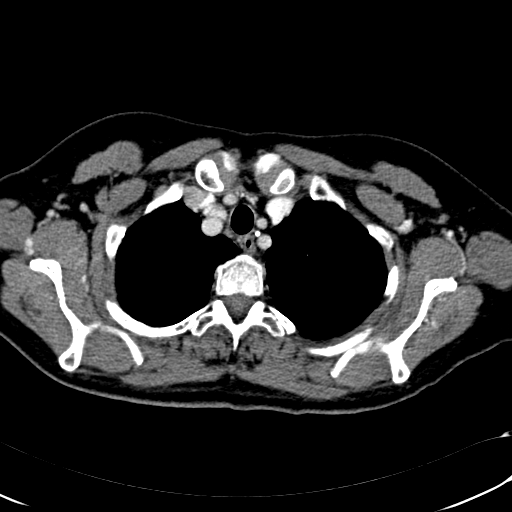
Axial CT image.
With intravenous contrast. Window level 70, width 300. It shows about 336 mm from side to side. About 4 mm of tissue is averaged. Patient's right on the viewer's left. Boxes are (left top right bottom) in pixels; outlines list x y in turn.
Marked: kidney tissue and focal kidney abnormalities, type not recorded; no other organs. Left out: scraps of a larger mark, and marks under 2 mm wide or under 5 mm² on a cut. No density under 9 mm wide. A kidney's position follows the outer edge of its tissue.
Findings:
The slice lies above the level of the kidneys, by roughly 23 cm; no kidney tissue is cut.